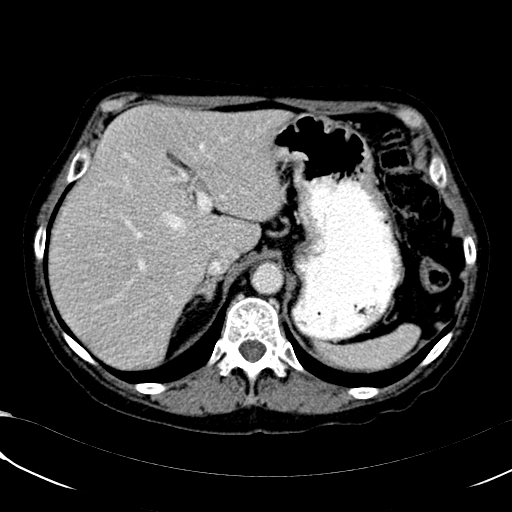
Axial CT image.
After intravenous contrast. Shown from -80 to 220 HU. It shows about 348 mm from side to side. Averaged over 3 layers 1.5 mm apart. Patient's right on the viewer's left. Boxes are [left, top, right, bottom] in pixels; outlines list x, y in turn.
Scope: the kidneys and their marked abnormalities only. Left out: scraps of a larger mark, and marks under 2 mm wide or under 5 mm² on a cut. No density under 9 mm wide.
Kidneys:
No kidney is on this slice, which lies less than 3 cm above the level of the kidneys.